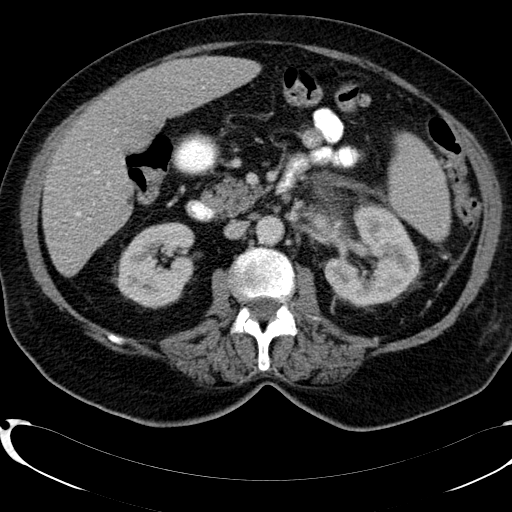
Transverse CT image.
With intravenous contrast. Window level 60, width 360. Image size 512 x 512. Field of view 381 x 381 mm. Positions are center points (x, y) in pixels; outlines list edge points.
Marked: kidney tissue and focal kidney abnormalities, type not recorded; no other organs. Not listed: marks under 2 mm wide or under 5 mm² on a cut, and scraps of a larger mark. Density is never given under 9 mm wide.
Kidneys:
Right kidney tissue: outline (169, 223) (183, 224) (186, 227) (188, 227) (194, 234) (194, 243) (188, 249) (184, 249) (183, 247) (161, 245) (155, 255) (153, 256) (153, 258) (156, 259) (156, 265) (164, 270) (168, 271) (172, 268) (173, 263) (177, 259) (188, 258) (192, 263) (192, 274) (191, 278) (185, 283) (183, 292) (176, 301) (168, 305) (160, 306) (159, 308) (151, 308) (150, 306) (142, 305) (139, 302) (136, 302) (131, 298) (126, 297) (121, 292) (117, 280) (118, 266) (120, 265) (120, 259) (122, 254) (140, 232) (152, 226) (158, 226) (159, 224). Left kidney tissue: outline (364, 207) (383, 208) (384, 210) (394, 215) (396, 219) (398, 219) (398, 221) (402, 224) (404, 230) (409, 235) (410, 240) (413, 243) (415, 249) (417, 250) (419, 259) (419, 271) (417, 277) (411, 283) (409, 288) (405, 290) (395, 300) (390, 302) (384, 302) (383, 304) (357, 306) (352, 304) (350, 301) (345, 300) (333, 290) (327, 278) (325, 277) (325, 263) (329, 259) (340, 258) (342, 261) (347, 261) (351, 263) (353, 266) (355, 266) (359, 270) (359, 274) (361, 277) (369, 280) (371, 277) (374, 276) (375, 271) (379, 266) (380, 259) (375, 255) (371, 253) (366, 253) (361, 249) (360, 232) (355, 222) (355, 212) (358, 211) (360, 208).
| Finding | Site and notes | Size | Density | Location |
|---|---|---|---|---|
| mass next to the left kidney | more likely arising from the adrenal gland than from the kidney | 22 x 10 mm | attenuation near 5 HU | center (329, 198) |
No abnormality is recorded in the right kidney on this cut.